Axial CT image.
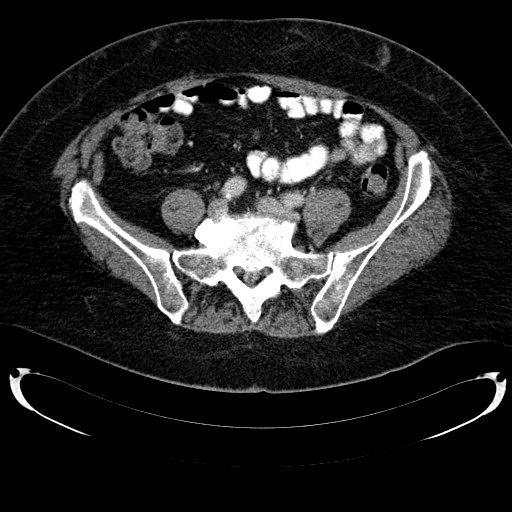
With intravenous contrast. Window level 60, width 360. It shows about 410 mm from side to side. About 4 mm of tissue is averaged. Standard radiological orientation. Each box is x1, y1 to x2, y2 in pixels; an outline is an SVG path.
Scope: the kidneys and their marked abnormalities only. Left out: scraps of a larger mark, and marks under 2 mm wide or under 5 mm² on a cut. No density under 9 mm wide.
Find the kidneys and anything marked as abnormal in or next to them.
The slice lies below the level of the kidney, by roughly 4 cm; no kidney tissue is cut.